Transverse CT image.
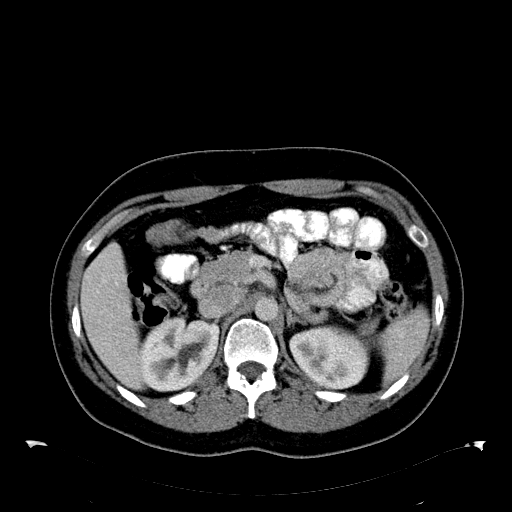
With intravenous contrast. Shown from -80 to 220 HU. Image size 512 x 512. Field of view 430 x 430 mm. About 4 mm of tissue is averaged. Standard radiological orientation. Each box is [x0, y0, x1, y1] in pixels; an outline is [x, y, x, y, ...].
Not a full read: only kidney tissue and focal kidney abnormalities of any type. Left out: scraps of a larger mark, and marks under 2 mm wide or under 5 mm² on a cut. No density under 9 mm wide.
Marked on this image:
Right kidney tissue: [139, 317, 221, 393]. Left kidney tissue: [287, 325, 370, 391]; the slice crosses its upper pole.
No focal lesion is recorded in either kidney on this cut.